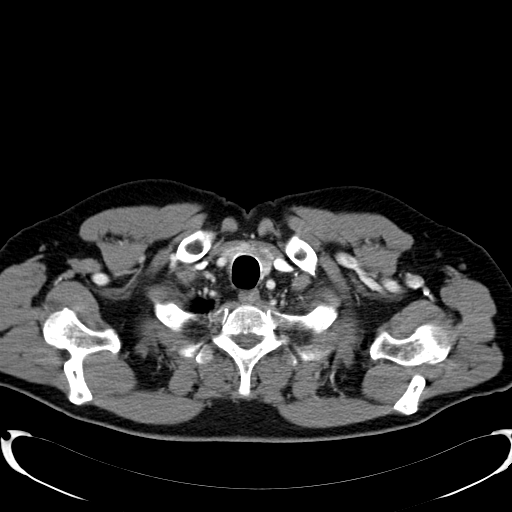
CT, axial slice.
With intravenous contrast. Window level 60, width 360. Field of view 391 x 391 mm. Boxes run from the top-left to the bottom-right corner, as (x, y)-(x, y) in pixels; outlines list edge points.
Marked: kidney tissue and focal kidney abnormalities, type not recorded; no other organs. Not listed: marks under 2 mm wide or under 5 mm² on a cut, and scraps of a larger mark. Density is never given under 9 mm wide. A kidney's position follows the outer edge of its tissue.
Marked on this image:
No kidney is on this slice, which lies about 31 cm above the level of the kidney.